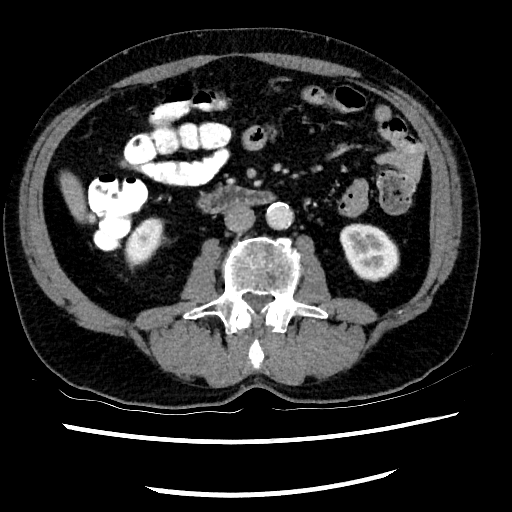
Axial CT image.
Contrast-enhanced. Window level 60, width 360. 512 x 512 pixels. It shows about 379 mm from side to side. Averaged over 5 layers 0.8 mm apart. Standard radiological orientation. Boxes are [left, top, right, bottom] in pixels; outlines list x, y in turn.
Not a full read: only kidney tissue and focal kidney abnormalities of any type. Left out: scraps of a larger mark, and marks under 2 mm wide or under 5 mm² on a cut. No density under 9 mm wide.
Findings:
Right kidney [124, 215, 165, 267]. The left renal parenchyma is at [338, 222, 401, 282], cut through its lower pole.
No focal abnormality is recorded in the right kidney on this cut.